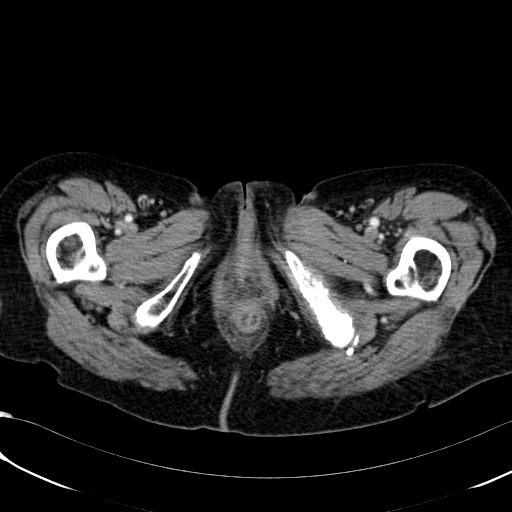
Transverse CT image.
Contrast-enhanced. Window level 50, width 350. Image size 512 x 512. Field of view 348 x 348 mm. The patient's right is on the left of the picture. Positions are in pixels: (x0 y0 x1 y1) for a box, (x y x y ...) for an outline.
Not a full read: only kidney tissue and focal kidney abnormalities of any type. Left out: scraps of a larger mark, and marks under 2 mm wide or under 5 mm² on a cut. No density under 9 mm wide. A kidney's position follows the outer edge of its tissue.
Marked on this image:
The slice lies below the level of the kidneys, by roughly 21 cm; no kidney tissue is cut.